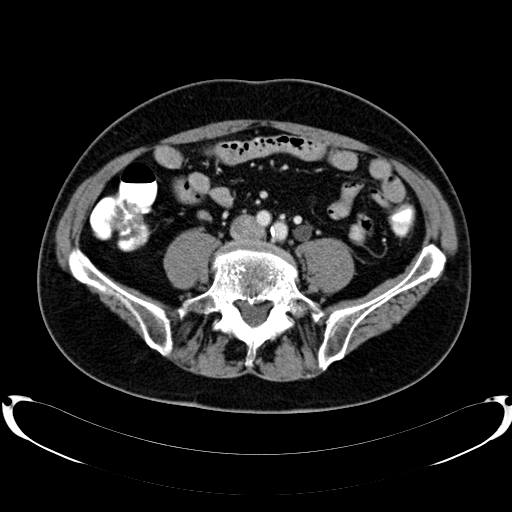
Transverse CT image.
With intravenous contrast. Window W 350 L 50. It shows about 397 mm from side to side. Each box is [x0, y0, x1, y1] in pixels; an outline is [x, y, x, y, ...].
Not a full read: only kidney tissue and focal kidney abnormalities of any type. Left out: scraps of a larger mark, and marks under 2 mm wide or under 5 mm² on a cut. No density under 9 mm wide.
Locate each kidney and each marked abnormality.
This slice is about 3 cm below the level of the kidneys and shows no kidney.